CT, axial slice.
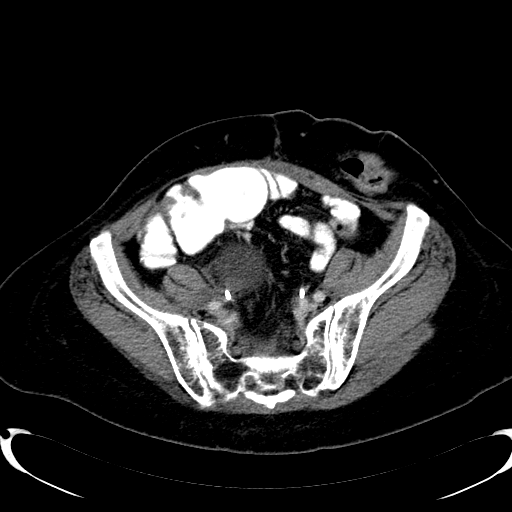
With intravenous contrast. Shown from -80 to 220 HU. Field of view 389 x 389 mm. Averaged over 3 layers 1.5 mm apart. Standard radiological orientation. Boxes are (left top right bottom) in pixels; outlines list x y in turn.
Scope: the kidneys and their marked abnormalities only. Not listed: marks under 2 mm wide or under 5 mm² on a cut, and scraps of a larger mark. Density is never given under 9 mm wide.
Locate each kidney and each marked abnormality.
The slice lies below the level of the kidneys, by about 10 cm; no kidney tissue is cut.